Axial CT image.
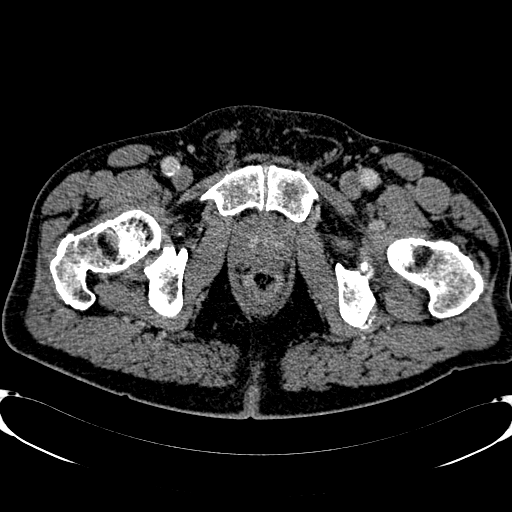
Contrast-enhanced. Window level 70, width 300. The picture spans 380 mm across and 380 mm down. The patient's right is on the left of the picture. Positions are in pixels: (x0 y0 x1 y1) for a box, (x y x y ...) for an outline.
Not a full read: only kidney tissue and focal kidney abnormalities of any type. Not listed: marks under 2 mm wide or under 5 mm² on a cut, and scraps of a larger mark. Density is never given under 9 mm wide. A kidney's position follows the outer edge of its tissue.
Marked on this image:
The slice lies below the level of the kidneys, by about 19 cm; no kidney tissue is cut.